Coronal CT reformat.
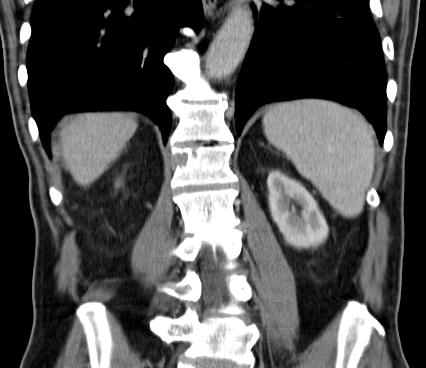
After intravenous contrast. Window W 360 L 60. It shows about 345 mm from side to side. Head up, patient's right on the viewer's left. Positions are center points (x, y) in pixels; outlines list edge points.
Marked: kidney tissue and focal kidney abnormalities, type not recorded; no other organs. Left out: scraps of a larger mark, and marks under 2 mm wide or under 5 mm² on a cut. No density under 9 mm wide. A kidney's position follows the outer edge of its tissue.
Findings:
No right kidney on this image. Left kidney tissue: outline (271, 170) (281, 170) (292, 178) (298, 180) (315, 199) (322, 214) (325, 217) (328, 226) (328, 236) (325, 242) (321, 245) (310, 248) (297, 248) (289, 244) (284, 239) (283, 235) (279, 231) (277, 225) (272, 218) (269, 208) (268, 198) (270, 193) (267, 186) (267, 179) (268, 174).